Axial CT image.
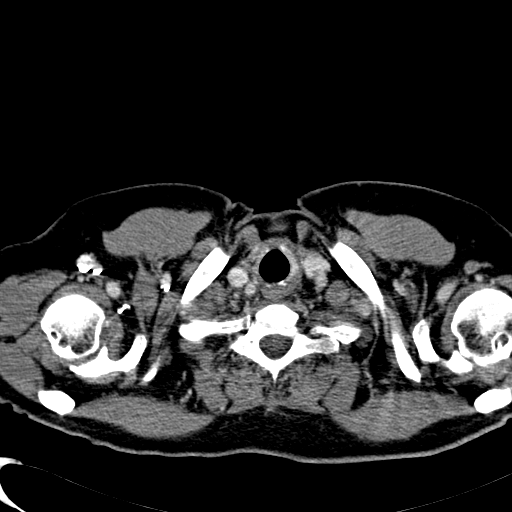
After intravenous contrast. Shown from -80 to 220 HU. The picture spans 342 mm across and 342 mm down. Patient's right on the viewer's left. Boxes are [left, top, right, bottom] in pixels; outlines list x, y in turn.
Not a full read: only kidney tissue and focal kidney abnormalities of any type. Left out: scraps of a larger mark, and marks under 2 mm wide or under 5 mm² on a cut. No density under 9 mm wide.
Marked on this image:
This slice is about 28 cm above the level of the kidneys and shows no kidney.